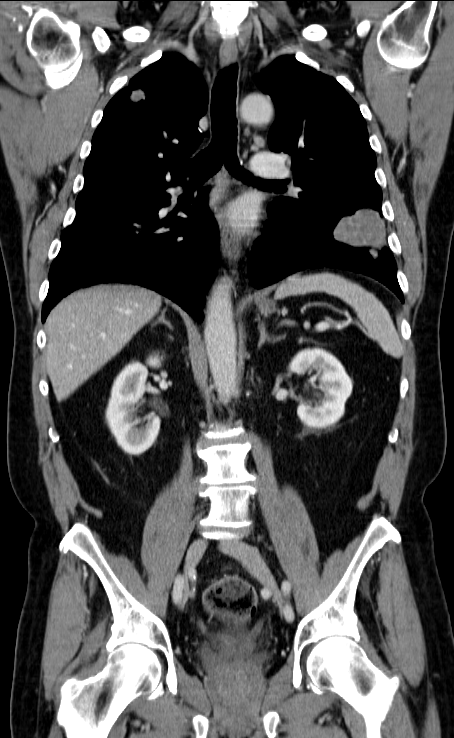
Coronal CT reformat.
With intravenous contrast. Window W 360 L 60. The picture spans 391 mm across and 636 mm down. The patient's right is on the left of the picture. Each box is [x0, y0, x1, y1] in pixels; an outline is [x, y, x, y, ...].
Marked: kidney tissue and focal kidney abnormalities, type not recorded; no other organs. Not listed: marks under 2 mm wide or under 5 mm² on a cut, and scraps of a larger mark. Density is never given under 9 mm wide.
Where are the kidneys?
Right kidney [104, 360, 162, 458]. Left kidney [288, 346, 355, 431].
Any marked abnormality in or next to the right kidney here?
No. No focal abnormality is marked in the right kidney on this image.
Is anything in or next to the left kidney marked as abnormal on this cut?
No. No focal abnormality is marked in the left kidney on this image.